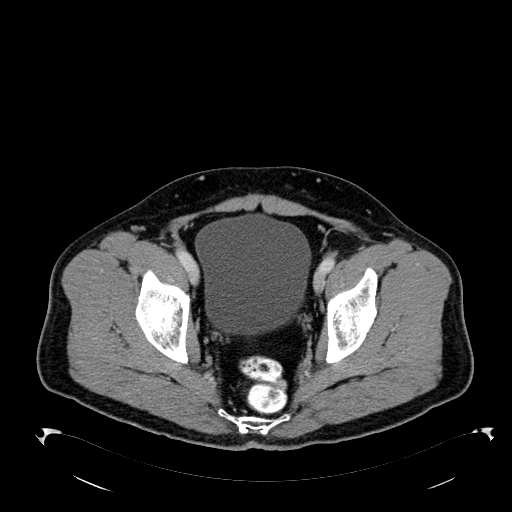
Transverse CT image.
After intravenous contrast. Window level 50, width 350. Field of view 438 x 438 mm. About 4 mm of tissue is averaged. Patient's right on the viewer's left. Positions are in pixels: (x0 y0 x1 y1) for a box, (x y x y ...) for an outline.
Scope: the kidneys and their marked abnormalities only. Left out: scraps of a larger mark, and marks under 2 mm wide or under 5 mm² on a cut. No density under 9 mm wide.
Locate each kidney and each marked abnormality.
No kidney is on this slice, which lies roughly 13 cm below the level of the kidneys.